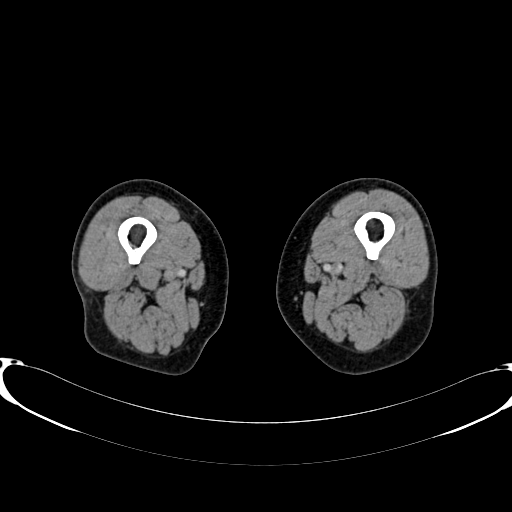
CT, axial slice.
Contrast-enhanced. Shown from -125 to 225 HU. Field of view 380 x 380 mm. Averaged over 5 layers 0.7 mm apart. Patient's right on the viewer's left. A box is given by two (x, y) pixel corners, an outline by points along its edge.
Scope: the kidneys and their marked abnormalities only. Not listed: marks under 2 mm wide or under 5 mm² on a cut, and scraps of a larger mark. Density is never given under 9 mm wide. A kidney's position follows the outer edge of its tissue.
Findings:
No kidney is on this slice, which lies roughly 39 cm below the level of the kidneys.